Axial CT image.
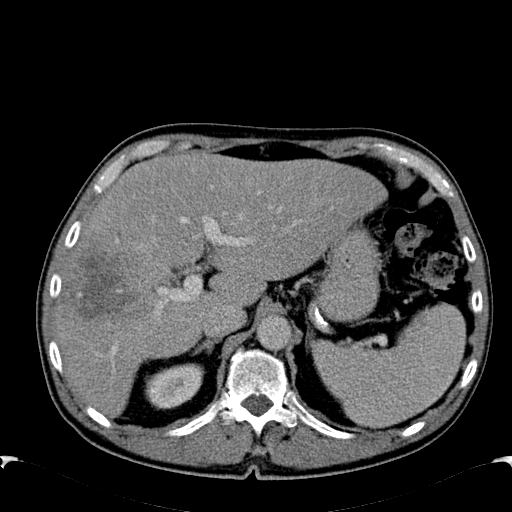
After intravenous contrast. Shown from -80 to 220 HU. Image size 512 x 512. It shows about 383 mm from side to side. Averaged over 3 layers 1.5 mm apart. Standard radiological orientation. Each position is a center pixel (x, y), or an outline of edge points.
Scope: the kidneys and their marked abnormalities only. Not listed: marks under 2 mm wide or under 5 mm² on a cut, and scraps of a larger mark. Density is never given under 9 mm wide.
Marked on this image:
Right kidney tissue: outline (185, 364) (197, 365) (202, 369) (202, 380) (196, 393) (178, 406) (160, 408) (152, 405) (147, 397) (147, 385) (149, 379) (161, 371) (169, 370), cut through its upper pole. The left kidney is not seen on this cut.
No focal abnormality is marked in the right kidney on this image.